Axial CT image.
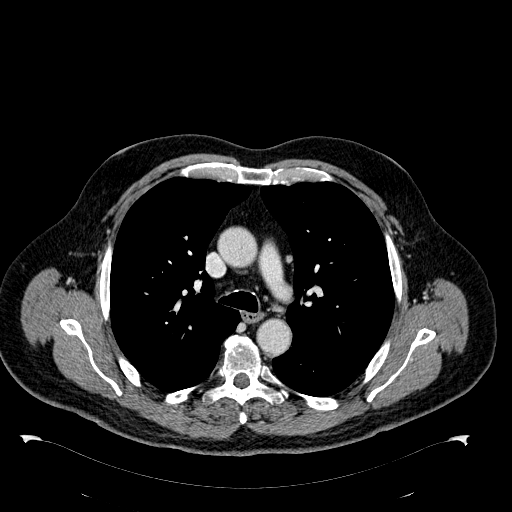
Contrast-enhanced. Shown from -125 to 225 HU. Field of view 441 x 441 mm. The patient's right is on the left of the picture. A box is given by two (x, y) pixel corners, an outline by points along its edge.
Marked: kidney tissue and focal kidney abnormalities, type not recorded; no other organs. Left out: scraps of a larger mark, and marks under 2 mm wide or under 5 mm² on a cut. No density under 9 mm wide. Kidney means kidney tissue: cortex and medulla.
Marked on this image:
The slice lies above the level of the kidneys, by about 15 cm; no kidney tissue is cut.